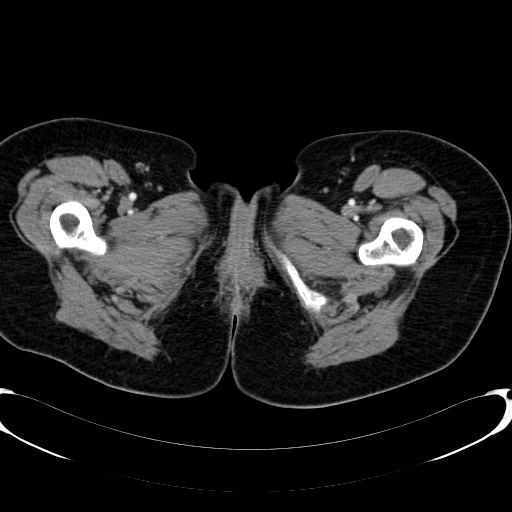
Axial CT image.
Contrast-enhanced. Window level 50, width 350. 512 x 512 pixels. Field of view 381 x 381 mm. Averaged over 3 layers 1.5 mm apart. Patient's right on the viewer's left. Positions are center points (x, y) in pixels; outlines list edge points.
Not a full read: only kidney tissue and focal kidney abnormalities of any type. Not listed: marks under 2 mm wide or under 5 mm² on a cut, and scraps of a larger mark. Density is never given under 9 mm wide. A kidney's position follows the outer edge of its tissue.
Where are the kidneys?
No kidney is on this slice, which lies roughly 22 cm below the level of the kidneys.
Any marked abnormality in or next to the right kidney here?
No.
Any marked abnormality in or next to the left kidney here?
No.